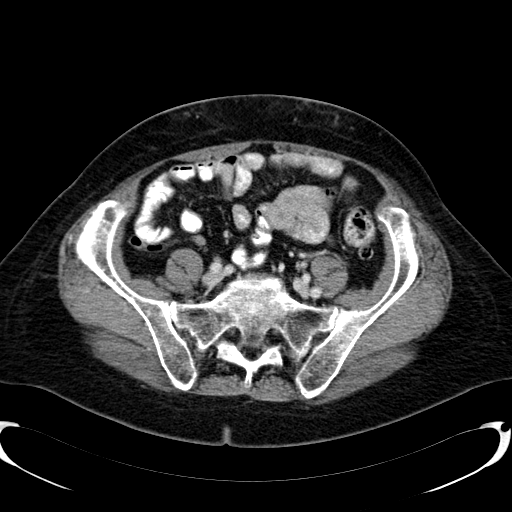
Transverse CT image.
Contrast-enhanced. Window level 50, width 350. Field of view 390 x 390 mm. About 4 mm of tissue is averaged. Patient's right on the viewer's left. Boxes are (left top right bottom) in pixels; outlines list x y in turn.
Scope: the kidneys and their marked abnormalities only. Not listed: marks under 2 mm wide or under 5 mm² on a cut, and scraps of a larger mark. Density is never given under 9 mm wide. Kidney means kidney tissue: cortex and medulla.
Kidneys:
This slice is roughly 7 cm below the level of the kidney and shows no kidney.